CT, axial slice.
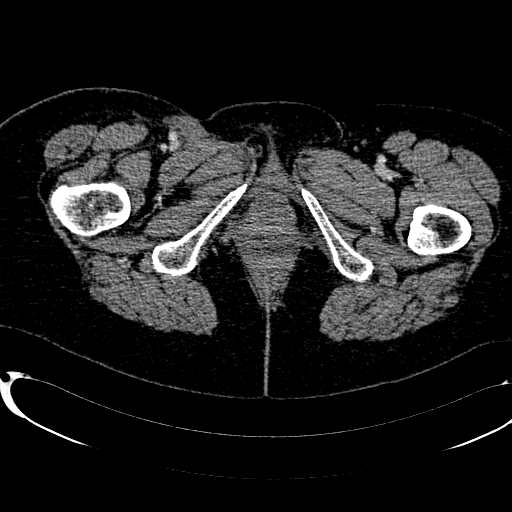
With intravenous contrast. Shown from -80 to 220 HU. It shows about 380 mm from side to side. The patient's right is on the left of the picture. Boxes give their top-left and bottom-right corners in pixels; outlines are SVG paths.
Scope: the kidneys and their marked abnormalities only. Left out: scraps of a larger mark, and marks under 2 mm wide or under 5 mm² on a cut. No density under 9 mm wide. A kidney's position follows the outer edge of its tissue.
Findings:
No kidney is on this slice, which lies roughly 19 cm below the level of the kidneys.